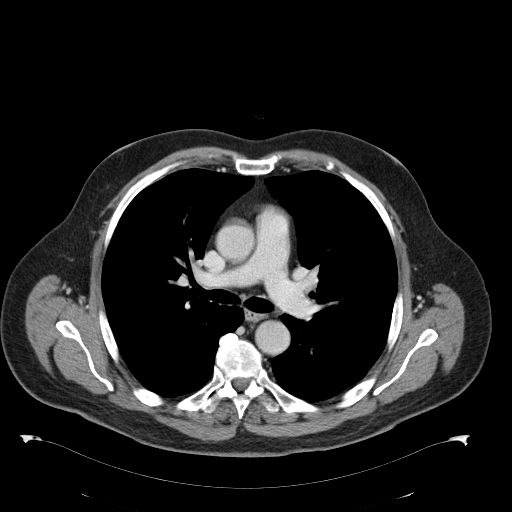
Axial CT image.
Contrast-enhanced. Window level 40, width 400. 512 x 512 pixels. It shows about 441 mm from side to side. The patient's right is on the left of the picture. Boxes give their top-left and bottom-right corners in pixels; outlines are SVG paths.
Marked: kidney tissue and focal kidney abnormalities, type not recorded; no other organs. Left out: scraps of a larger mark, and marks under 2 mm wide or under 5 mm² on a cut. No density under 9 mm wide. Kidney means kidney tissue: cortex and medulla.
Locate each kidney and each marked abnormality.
The slice lies above the level of the kidneys, by roughly 13 cm; no kidney tissue is cut.